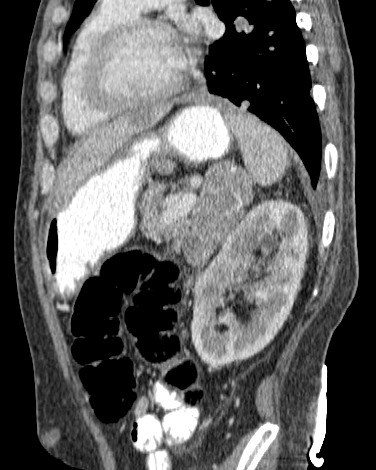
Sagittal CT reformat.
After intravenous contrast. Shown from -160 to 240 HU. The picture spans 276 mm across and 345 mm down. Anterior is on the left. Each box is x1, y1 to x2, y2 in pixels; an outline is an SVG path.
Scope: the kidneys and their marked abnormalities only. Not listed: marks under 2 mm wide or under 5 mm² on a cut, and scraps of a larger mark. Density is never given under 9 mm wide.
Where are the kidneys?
Left kidney tissue: x1=190 y1=198 x2=309 y2=368.
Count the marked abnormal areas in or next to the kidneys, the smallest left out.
None.
The left kidney shows no marked abnormality here.